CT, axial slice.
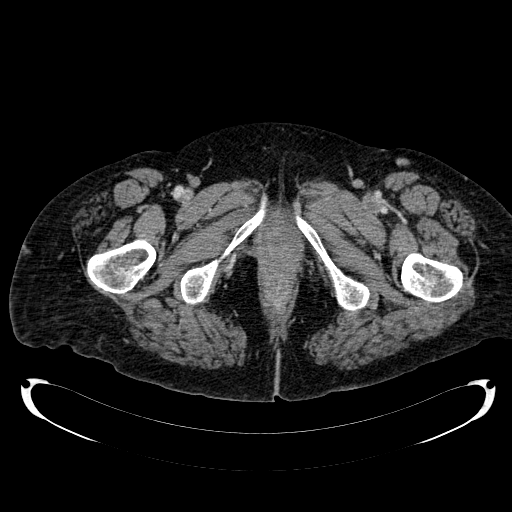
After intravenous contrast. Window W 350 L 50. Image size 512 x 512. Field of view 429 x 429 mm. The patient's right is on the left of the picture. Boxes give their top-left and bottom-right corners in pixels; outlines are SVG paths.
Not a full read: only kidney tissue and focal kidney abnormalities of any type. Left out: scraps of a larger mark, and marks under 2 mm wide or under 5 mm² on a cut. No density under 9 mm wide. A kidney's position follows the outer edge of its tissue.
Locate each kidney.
The slice lies below the level of the kidney, by roughly 21 cm; no kidney tissue is cut.
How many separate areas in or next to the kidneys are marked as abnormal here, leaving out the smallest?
None.